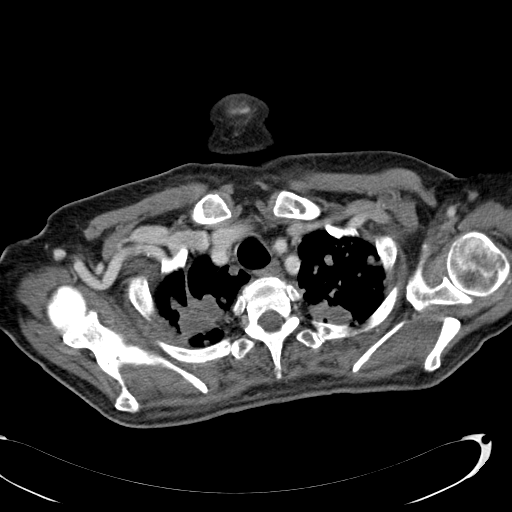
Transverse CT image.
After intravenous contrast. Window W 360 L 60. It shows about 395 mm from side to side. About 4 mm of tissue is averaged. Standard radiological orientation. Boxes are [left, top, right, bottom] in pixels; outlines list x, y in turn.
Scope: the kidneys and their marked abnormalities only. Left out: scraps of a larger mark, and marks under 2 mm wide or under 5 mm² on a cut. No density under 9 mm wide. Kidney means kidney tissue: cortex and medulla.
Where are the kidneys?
No kidney is on this slice, which lies roughly 23 cm above the level of the kidneys.
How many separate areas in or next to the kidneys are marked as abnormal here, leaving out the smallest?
None.